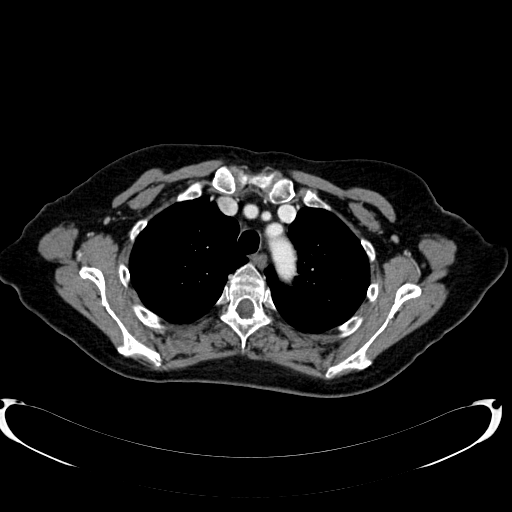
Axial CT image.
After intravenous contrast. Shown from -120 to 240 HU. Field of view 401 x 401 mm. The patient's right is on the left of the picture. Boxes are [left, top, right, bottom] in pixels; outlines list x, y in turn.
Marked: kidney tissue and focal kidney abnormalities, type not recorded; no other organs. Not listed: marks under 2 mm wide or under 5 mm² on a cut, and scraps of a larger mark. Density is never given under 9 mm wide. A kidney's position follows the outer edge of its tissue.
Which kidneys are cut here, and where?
This slice is about 19 cm above the level of the kidneys and shows no kidney.
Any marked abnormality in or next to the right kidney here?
No.
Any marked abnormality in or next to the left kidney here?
No.